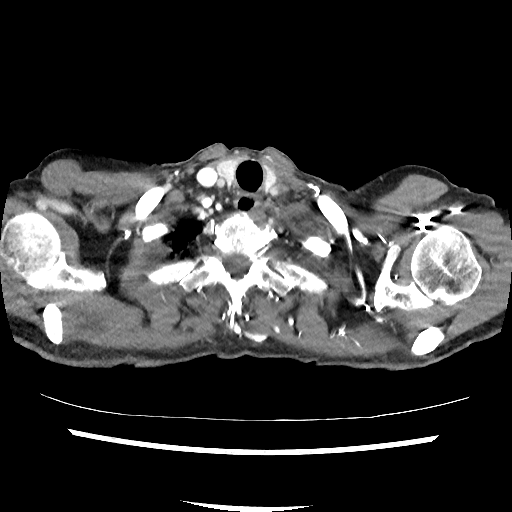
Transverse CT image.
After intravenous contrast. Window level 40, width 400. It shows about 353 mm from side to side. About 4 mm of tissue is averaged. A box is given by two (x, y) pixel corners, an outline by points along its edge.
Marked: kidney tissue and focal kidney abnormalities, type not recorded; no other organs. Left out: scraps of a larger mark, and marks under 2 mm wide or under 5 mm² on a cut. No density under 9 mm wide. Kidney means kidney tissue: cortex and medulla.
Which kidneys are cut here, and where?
This slice is roughly 24 cm above the level of the kidneys and shows no kidney.
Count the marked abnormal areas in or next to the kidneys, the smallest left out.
None.